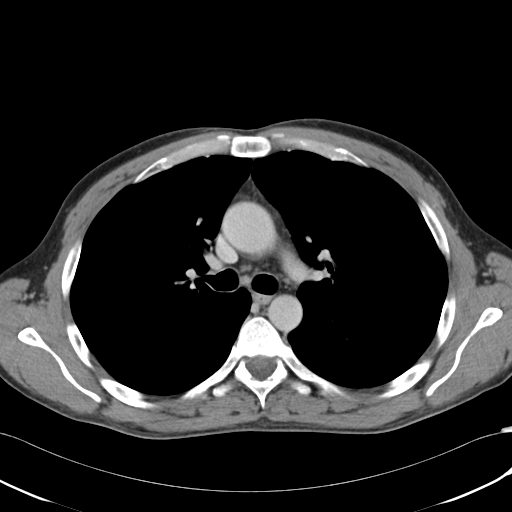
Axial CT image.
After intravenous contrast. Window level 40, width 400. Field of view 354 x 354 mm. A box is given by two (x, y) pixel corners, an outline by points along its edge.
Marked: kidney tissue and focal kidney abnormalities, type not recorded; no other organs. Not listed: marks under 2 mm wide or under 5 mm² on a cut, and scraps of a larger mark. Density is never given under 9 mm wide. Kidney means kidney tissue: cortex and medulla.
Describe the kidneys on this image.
This slice is about 19 cm above the level of the kidneys and shows no kidney.